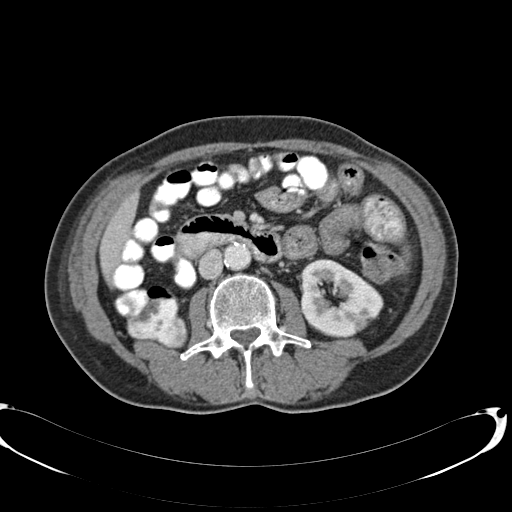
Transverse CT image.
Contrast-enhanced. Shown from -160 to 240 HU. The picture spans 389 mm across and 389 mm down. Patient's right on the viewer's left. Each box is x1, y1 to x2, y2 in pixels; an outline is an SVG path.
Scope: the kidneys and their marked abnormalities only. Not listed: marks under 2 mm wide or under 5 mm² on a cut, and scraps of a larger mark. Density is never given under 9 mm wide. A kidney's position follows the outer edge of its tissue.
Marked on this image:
The right kidney is absent. Left kidney tissue: outline M324 259L327 261L336 262L339 265L345 267L347 270L354 272L356 275L365 280L370 286L374 288L382 297L383 307L380 310L379 315L375 319L365 321L362 318L358 317L353 322V323L358 329V332L353 336H330L329 334L321 332L320 330L309 324L307 318L304 315L303 306L301 305V297L303 296L301 290L303 271L305 267L310 265L311 263L323 261Z, cut through its lower third.
| Finding and side | Description | Size on this cut | Attenuation | Position |
|---|---|---|---|---|
| lesion, left kidney | posterolateral part | 1.0 x 0.9 cm | average density 70 HU, lower than the kidney tissue beside it (about 130 HU) | x1=352 y1=316 x2=368 y2=331 |
| lesion, left kidney | only its edge is cut here | - | - | x1=360 y1=308 x2=369 y2=316 |